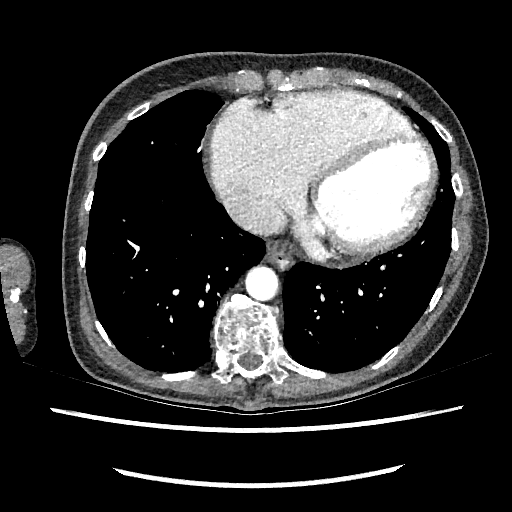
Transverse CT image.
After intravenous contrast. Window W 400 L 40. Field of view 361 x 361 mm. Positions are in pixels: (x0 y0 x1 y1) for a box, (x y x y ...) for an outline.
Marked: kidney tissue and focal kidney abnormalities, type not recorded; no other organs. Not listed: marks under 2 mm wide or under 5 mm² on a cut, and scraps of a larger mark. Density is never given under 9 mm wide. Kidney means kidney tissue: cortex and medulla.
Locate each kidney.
This slice is roughly 3 cm above the level of the kidneys and shows no kidney.
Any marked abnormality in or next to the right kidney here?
No.
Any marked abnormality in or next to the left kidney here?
No.